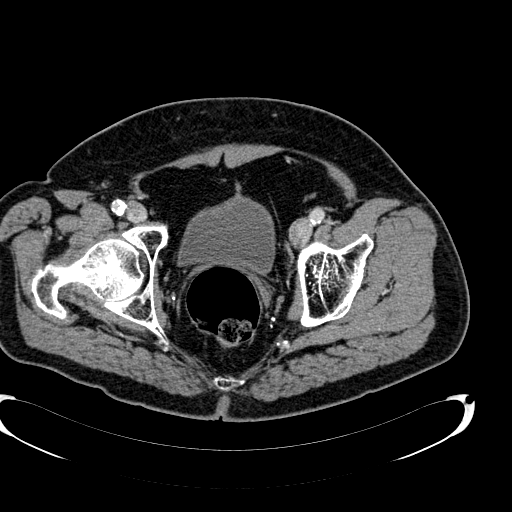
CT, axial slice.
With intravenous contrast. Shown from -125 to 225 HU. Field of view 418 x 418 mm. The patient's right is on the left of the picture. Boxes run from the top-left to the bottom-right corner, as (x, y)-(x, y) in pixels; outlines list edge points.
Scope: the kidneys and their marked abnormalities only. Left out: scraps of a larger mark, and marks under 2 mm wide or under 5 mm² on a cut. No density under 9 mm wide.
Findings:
This slice is about 13 cm below the level of the kidneys and shows no kidney.